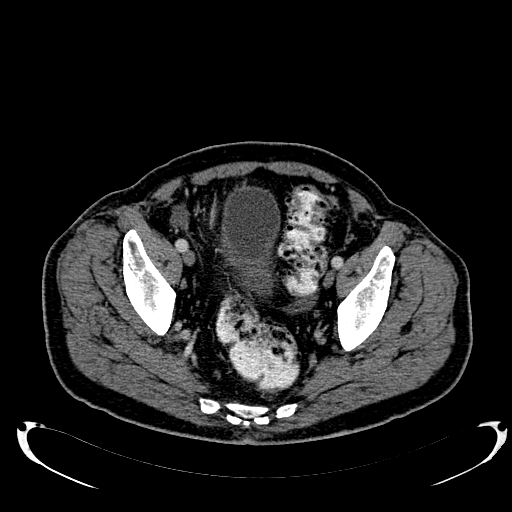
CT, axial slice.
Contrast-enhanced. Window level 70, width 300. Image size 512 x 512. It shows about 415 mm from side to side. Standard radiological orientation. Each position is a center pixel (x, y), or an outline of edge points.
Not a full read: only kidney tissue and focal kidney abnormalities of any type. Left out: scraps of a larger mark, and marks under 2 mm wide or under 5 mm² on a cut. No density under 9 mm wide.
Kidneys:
The slice lies below the level of the kidneys, by roughly 12 cm; no kidney tissue is cut.